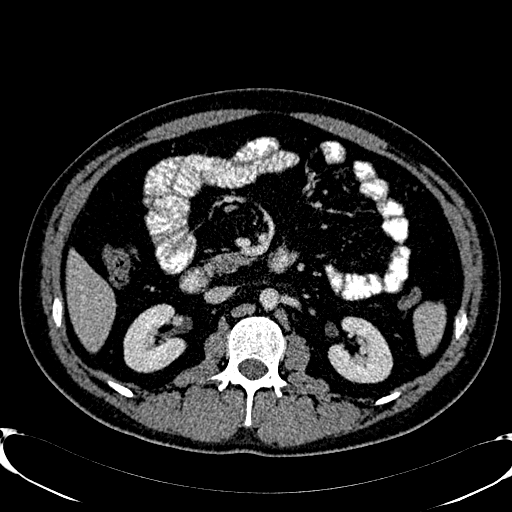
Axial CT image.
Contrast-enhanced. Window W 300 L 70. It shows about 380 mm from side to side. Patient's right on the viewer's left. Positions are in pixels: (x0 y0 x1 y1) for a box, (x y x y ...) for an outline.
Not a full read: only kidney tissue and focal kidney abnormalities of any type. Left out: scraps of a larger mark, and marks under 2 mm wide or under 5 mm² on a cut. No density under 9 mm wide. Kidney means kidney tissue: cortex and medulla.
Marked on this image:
The right renal parenchyma is at (121 303 188 375). Left kidney (327 314 395 385).
No focal abnormality is marked in either kidney on this image.